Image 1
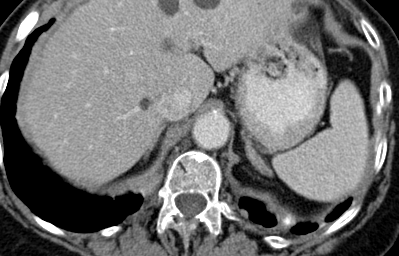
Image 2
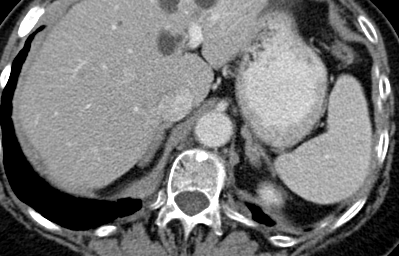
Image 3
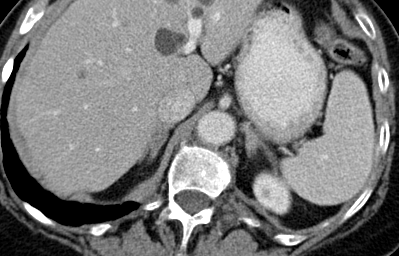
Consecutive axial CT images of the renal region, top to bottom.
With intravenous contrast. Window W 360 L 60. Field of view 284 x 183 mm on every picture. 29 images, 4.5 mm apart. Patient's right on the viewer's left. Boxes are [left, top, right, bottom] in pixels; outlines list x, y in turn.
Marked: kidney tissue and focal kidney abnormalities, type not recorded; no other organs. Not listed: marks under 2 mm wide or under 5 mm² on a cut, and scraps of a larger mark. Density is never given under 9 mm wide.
Left kidney: first seen on image 2. Image 3: left kidney [252, 171, 292, 216]. Images 1 to 3: no lesion recorded.
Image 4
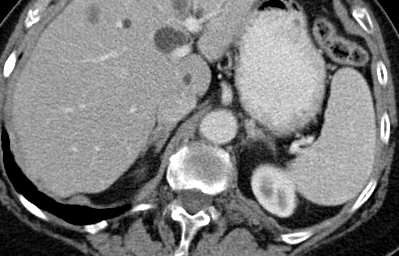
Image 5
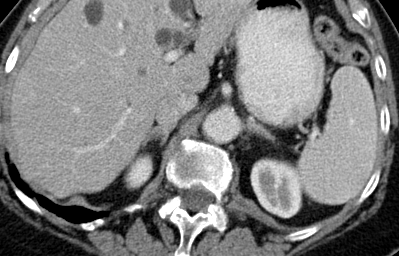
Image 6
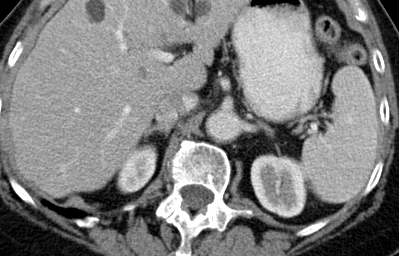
The right kidney comes into view on image 5. Image 6: right kidney [117, 146, 158, 195] and left kidney [249, 154, 308, 220]. No lesion is marked on images 4 to 6.
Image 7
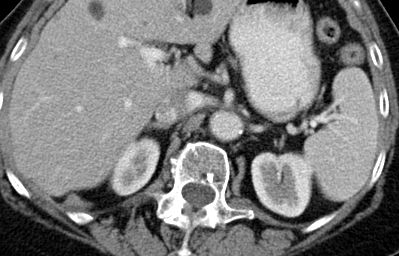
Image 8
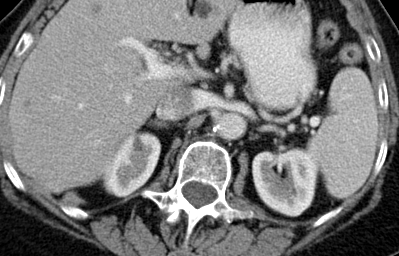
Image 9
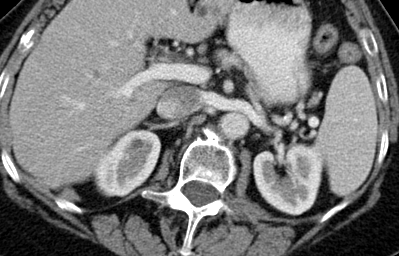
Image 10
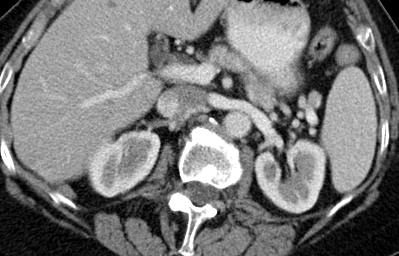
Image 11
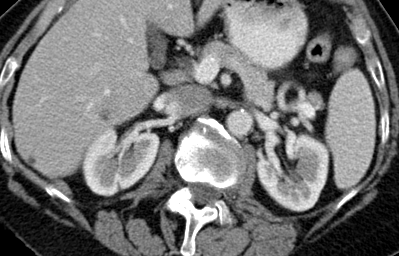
Image 10: right kidney [86, 129, 162, 199] and left kidney [253, 137, 327, 216]. 10 mm lesion of the right kidney, anterior upper pole, seen from image 8 to 9; on image 8 it is at [132, 137, 144, 152]. Lesion of the right kidney, posterior upper pole, 6 mm, on image 11 at [117, 182, 122, 191].
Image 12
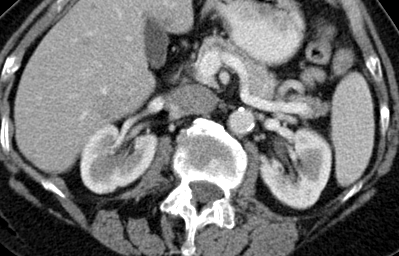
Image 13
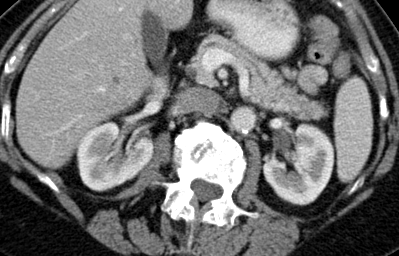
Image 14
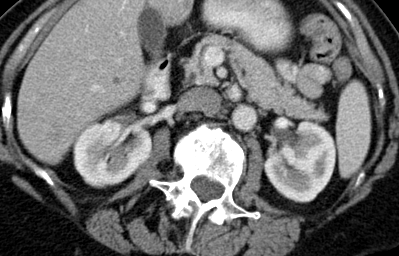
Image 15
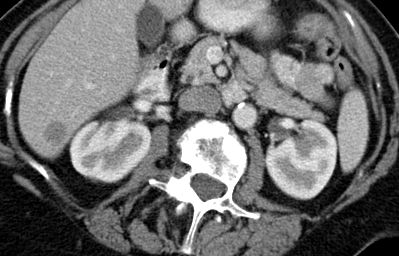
On image 15, right kidney [68, 119, 153, 185] and left kidney [264, 118, 339, 202].
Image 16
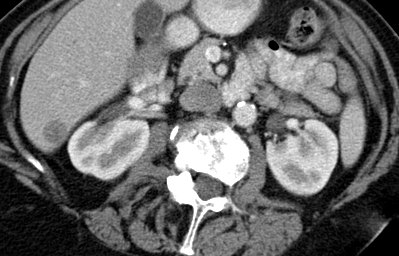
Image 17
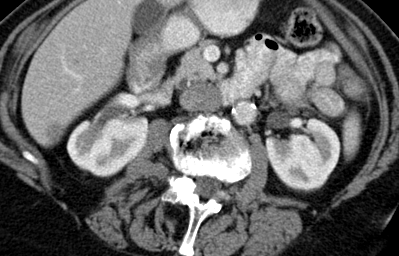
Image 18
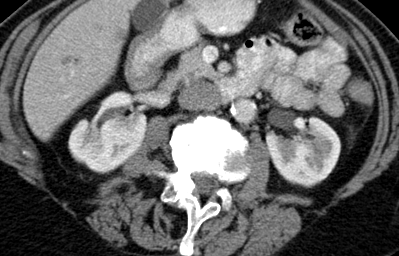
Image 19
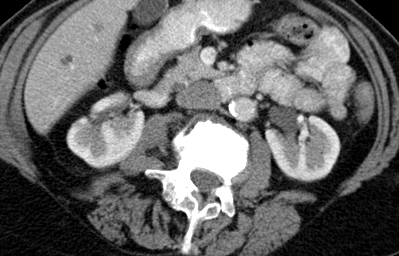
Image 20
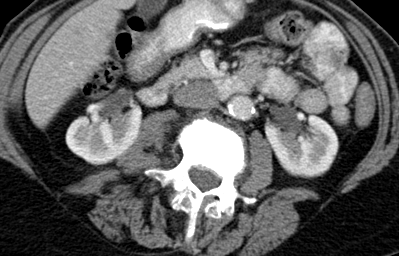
Image 17: right kidney [65, 115, 149, 179] and left kidney [264, 116, 342, 193]. 6 mm lesion of the right kidney, anterolateral part, at the junction of the lower pole and mid portion, seen on image 19, [72, 120, 81, 127].
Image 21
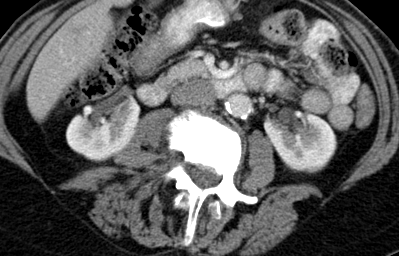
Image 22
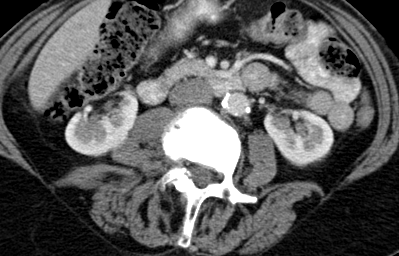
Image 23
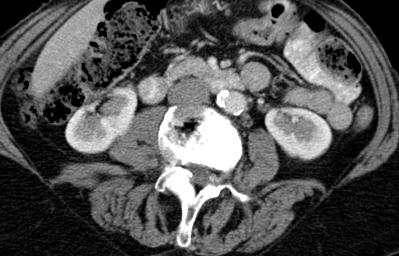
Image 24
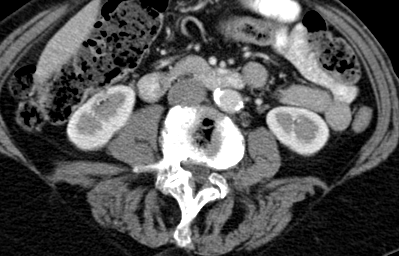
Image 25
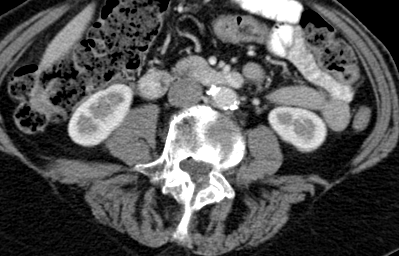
On image 25, right kidney [66, 82, 134, 148] and left kidney [266, 105, 329, 154]. Lesion of the right kidney, seen on image 25, [118, 96, 125, 103]; smaller than 5 mm in this plane.
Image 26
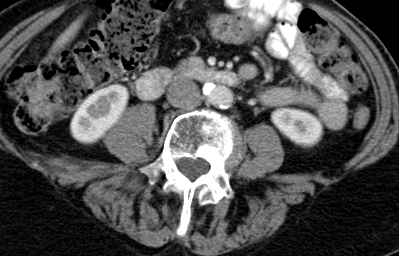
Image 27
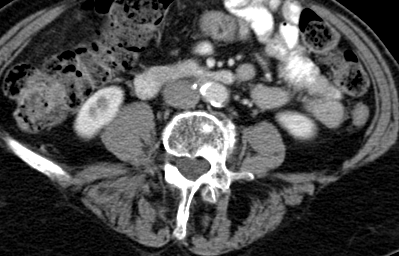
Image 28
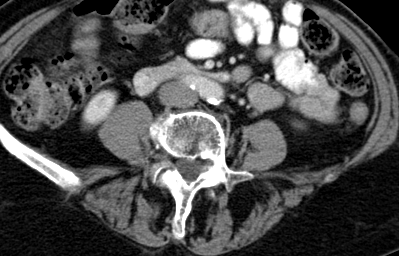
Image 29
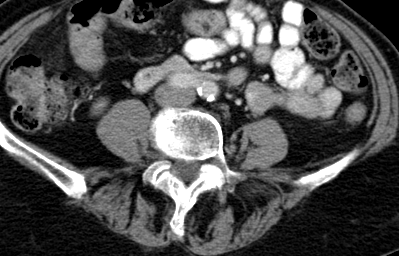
Image 27: right kidney [74, 84, 125, 140] and left kidney [276, 109, 319, 141]. The left kidney ends on image 27. Right kidney: last seen on image 29.
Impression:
The right kidney measures about 13 cm from pole to pole (tissue volume about 150 mL), with four marked lesions.
The left kidney measures about 13.5 cm from pole to pole (tissue volume about 160 mL), with no marked lesions.